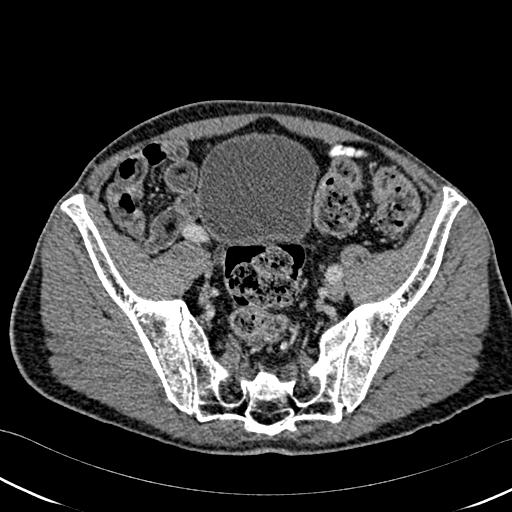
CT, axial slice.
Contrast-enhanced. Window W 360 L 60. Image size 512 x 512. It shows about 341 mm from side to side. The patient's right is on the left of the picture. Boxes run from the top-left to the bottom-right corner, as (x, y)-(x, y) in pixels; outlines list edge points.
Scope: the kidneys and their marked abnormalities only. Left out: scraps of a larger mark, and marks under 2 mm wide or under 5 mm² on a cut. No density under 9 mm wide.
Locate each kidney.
This slice is roughly 11 cm below the level of the kidneys and shows no kidney.
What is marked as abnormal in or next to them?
None.